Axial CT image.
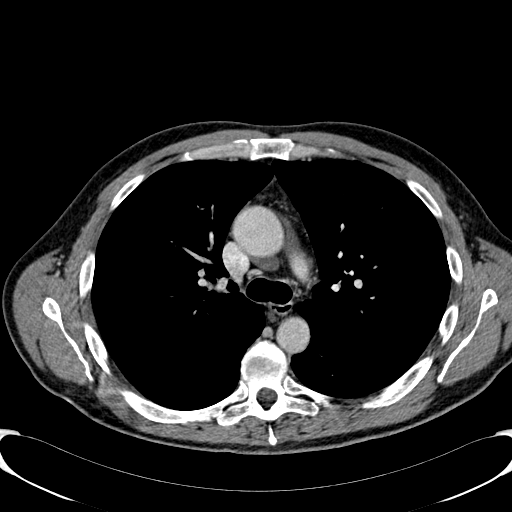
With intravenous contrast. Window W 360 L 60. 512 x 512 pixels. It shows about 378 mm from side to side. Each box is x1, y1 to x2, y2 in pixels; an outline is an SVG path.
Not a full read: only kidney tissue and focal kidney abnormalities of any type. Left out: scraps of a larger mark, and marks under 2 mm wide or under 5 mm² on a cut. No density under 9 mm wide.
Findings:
No kidney is on this slice, which lies about 19 cm above the level of the kidney.